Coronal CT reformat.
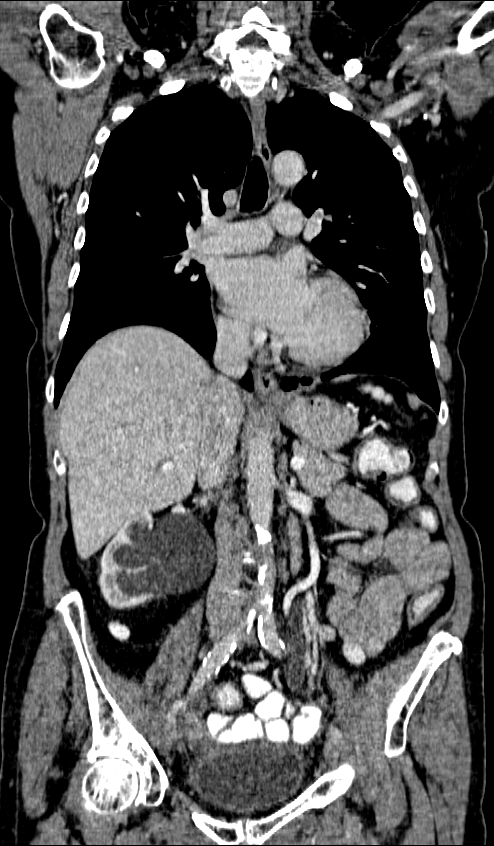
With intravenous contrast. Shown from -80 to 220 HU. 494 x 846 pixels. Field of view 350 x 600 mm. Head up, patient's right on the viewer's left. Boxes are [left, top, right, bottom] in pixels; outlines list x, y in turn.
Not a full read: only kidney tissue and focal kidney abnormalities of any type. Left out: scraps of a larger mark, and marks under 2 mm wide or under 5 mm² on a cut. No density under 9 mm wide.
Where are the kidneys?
Right kidney tissue: outline [140, 514, 147, 514, 152, 519, 154, 526, 152, 529, 146, 529, 144, 527, 134, 527, 130, 530, 130, 532, 133, 534, 132, 544, 130, 546, 124, 546, 115, 552, 117, 556, 114, 558, 116, 561, 115, 565, 121, 568, 121, 571, 118, 571, 116, 573, 116, 578, 125, 588, 131, 588, 131, 591, 134, 594, 152, 595, 141, 605, 136, 605, 134, 607, 129, 607, 127, 609, 118, 609, 110, 605, 106, 598, 101, 594, 99, 578, 101, 574, 100, 565, 105, 548, 118, 533, 118, 530, 130, 520]. No left kidney on this image.
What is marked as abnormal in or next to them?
The right kidney shows no marked abnormality here.